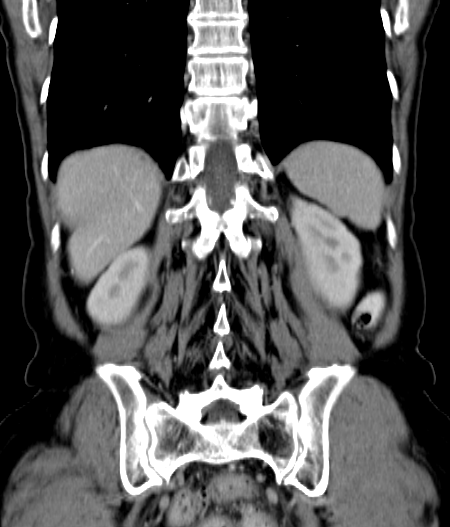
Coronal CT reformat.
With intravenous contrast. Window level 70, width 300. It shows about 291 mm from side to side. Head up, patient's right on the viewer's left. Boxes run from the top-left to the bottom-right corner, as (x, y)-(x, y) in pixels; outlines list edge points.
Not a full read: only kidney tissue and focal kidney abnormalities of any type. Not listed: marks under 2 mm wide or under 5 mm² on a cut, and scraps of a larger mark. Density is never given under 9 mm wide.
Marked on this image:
Right kidney tissue: outline (137, 246) (143, 246) (148, 250) (150, 257) (150, 266) (148, 268) (148, 278) (141, 291) (137, 304) (131, 314) (123, 321) (116, 323) (111, 327) (101, 327) (93, 320) (88, 312) (87, 302) (91, 291) (97, 284) (101, 276) (108, 270) (112, 263) (122, 253). Left kidney tissue: outline (297, 199) (317, 205) (340, 221) (353, 235) (360, 249) (359, 284) (355, 298) (348, 309) (343, 311) (339, 311) (337, 309) (331, 309) (317, 294) (313, 278) (311, 276) (297, 233) (292, 223) (291, 205).
No focal abnormality is recorded in either kidney on this cut.